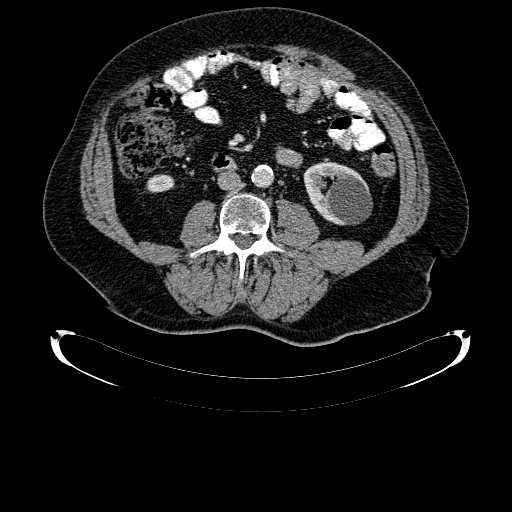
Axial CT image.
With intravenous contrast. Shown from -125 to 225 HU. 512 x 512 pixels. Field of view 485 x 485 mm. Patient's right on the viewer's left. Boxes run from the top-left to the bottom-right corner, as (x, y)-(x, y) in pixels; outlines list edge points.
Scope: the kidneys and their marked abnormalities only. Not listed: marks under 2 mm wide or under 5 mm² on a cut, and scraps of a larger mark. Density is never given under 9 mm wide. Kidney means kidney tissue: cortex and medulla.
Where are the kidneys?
Right kidney (144, 172)-(177, 195), at the level of its lower third. Left kidney tissue: outline (322, 163) (335, 163) (347, 167) (357, 172) (366, 184) (364, 185) (359, 180) (352, 177) (345, 178) (335, 182) (333, 178) (329, 178) (326, 179) (323, 183) (324, 188) (330, 186) (327, 193) (329, 208) (334, 215) (342, 221) (346, 222) (347, 225) (338, 225) (328, 221) (315, 208) (309, 199) (305, 186) (304, 175) (309, 168), cut through its lower third.
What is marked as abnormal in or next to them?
4.6 x 4.2 cm lesion of the left kidney, posterolateral part, outline (348, 177) (357, 178) (360, 180) (365, 185) (372, 199) (372, 210) (370, 215) (358, 224) (349, 224) (341, 221) (332, 214) (328, 206) (327, 192) (330, 187) (336, 181); average density 10 HU, close to water in density.
No lesion is recorded in the right kidney on this cut.